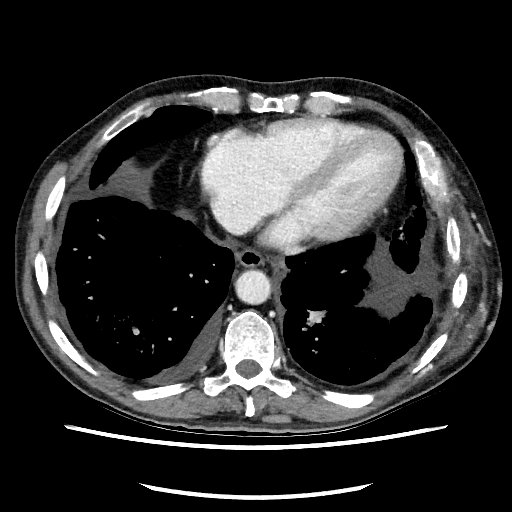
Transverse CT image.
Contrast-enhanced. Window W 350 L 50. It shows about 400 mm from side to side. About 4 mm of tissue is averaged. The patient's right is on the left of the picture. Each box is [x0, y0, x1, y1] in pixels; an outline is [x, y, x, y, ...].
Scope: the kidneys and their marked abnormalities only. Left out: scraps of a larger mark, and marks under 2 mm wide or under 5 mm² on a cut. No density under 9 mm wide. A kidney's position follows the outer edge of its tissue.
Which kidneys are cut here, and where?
This slice is roughly 5 cm above the level of the kidneys and shows no kidney.
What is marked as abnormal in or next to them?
None.